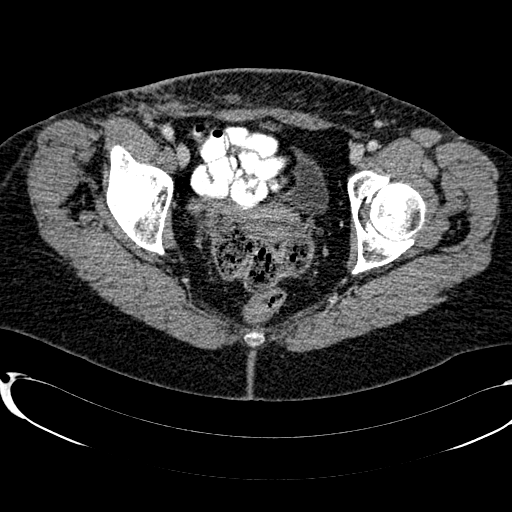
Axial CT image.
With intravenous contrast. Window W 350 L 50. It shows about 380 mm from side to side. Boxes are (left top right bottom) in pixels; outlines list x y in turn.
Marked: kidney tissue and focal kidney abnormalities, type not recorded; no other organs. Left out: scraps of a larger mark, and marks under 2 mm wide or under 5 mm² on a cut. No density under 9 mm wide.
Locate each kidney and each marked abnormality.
This slice is roughly 12 cm below the level of the kidneys and shows no kidney.